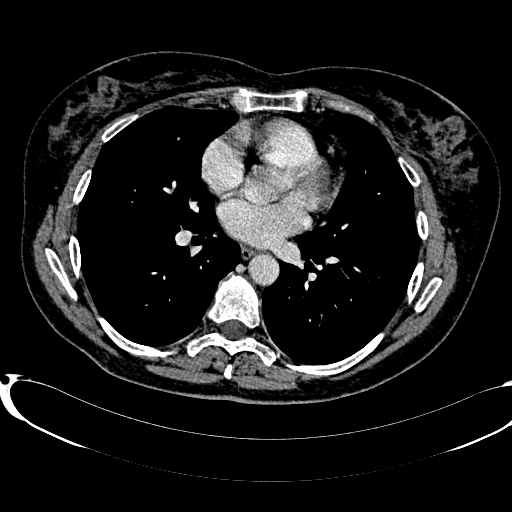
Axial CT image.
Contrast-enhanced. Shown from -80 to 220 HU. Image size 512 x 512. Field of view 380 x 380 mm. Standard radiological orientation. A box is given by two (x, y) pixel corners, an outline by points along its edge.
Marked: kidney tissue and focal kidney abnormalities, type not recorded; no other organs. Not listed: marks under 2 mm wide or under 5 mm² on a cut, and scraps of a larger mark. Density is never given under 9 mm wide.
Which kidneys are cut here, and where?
No kidney is on this slice, which lies about 14 cm above the level of the kidneys.
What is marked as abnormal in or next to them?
None.